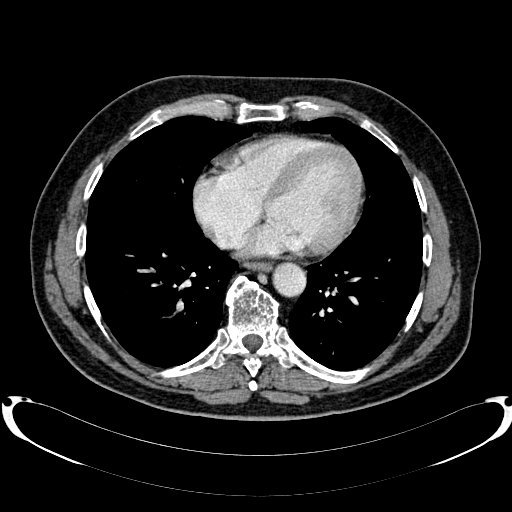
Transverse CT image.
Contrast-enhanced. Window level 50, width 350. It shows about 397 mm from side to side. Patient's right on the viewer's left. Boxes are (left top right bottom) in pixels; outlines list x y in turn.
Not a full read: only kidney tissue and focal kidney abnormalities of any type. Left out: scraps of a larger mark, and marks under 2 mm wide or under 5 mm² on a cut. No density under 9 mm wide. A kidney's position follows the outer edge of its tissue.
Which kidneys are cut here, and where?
This slice is roughly 11 cm above the level of the kidneys and shows no kidney.
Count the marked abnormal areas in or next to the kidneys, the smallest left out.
None.